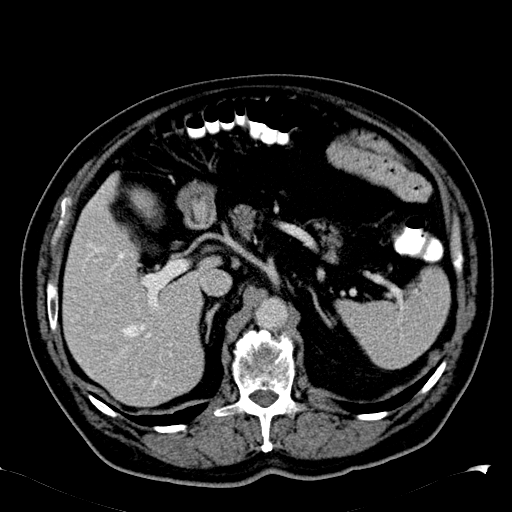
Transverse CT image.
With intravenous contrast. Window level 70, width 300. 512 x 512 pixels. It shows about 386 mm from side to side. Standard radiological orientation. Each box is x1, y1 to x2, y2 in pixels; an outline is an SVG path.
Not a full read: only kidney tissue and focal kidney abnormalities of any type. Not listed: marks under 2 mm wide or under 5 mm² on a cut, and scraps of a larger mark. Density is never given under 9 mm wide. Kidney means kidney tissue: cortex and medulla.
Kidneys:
This slice is less than 3 cm above the level of the kidney and shows no kidney.